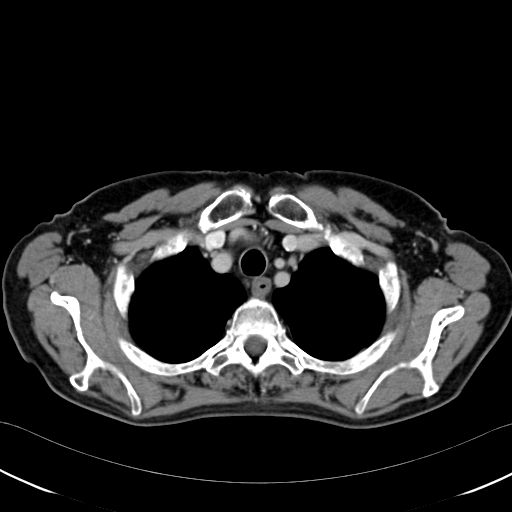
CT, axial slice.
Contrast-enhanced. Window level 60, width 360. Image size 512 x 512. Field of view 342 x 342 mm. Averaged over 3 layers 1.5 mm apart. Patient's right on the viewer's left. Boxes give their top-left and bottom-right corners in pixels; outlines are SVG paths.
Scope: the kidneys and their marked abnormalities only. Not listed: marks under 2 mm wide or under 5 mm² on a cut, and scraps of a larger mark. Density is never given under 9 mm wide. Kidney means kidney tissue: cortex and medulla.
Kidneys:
No kidney is on this slice, which lies roughly 24 cm above the level of the kidneys.